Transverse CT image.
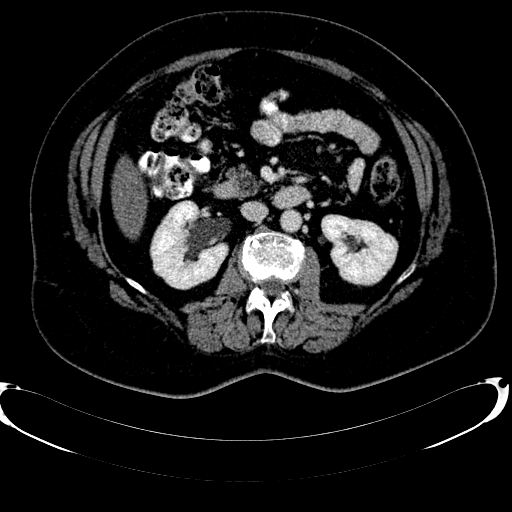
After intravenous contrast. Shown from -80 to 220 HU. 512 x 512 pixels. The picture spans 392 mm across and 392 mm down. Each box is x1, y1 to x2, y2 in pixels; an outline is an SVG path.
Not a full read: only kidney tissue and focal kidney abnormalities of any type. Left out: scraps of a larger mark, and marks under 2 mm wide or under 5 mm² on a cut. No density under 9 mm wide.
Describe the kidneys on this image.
Right kidney tissue: outline M183 201H192L197 206V218L193 222L188 223L185 227L189 232L183 243L181 244V247L184 252L185 262L195 263L207 248L217 247V245H225L228 247V254L223 260L220 268L218 266V267L217 272L214 276L208 280L198 283L194 287H191L189 289H178L171 287L162 277L159 276L153 268V260L151 255V242L152 244L155 233L162 221L175 205Z, cut through its mid portion. Left kidney tissue: outline M331 214L342 215L355 220L369 221L379 226L385 233L396 239L398 242L397 258L395 263L392 265L391 269L383 277L372 284H359L356 282L346 280L340 274L331 257V252L333 250L334 246L327 238L325 232L321 229L322 220L325 216Z.
No focal abnormality is marked in either kidney on this image.